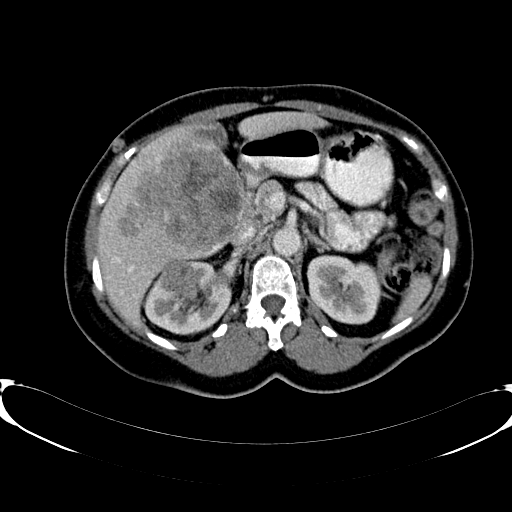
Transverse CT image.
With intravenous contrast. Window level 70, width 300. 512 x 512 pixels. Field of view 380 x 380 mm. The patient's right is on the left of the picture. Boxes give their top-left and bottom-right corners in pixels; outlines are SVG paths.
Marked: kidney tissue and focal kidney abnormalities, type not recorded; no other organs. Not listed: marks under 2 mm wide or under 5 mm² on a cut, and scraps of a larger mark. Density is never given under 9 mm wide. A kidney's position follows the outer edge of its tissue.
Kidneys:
Right kidney tissue: outline M189 261L207 264L213 267L216 271L224 272L229 278L231 292L223 314L212 326L204 328L199 332L192 334H175L172 331H168L167 329L154 324L150 320L146 313V303L150 292L162 275L163 287L167 292L181 298L190 297L192 306L194 308H206L209 304V296L201 292L197 294L202 274L199 271L194 270L185 263Z. The left renal parenchyma is at x1=305 y1=254 x2=384 y2=325; the slice crosses its upper third.
[{"finding": "focal abnormality", "kidney": "right", "site": "anterior part", "size": "30 by 29 mm", "density": "about 60 HU inside, lower than the kidney tissue beside it (about 105 HU)", "location": "x1=162 y1=262 x2=203 y2=299"}]
No focal abnormality is recorded in the left kidney on this cut.